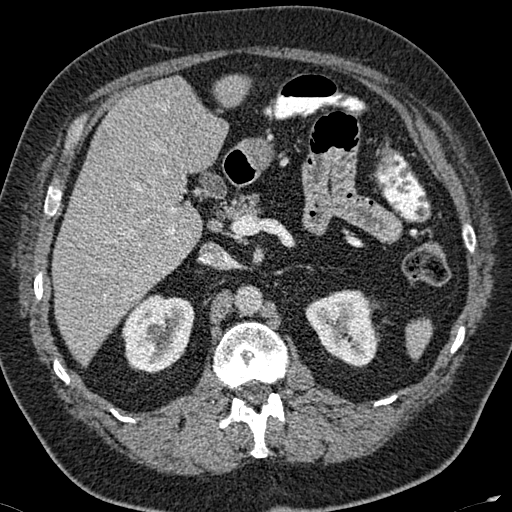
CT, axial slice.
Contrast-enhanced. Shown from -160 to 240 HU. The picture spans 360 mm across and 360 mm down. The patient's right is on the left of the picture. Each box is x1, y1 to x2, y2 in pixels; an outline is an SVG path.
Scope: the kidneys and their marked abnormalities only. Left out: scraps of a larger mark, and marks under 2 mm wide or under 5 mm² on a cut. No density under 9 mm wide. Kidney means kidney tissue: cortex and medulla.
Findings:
Right kidney tissue: outline M155 294H159L167 300L172 298L186 300L191 304L193 313L195 314V320L193 322L188 346L186 347L182 356L178 360L175 361L171 366L162 368L159 371L138 370L137 368L132 367L129 364L127 355L125 354V339L122 331L124 330L125 321L127 320L131 311L139 303L143 302L148 297L154 296Z, at the level of its upper pole. Left kidney tissue: outline M343 290H357L358 292L363 293L371 304V322L374 326L375 335L378 338L377 350L375 351L374 357L371 359L370 363L365 364L364 366H353L352 364H348L346 361L341 360L336 356H333L329 351H327V349L321 344L319 335L313 329L309 320L307 319L306 310L311 303L315 302L316 300L323 299L324 297L329 296L330 294L342 292Z, cut through its upper pole.
No focal abnormality is marked in either kidney on this image.